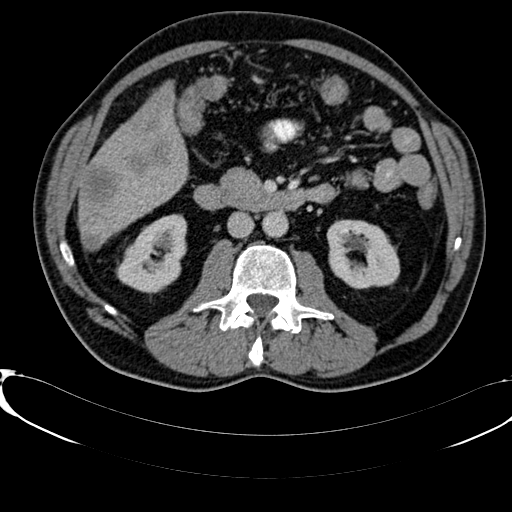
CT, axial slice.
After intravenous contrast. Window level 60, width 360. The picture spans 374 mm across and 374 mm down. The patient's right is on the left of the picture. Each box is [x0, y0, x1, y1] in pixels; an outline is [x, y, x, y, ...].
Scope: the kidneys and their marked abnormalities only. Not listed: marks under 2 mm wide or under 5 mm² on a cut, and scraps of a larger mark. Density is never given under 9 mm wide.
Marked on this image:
Right kidney tissue: outline [171, 215, 182, 215, 181, 216, 188, 223, 188, 233, 186, 234, 185, 239, 186, 252, 181, 260, 181, 272, 179, 273, 178, 278, 162, 292, 157, 293, 141, 292, 135, 287, 126, 285, 118, 277, 120, 264, 123, 262, 123, 259, 125, 258, 126, 249, 131, 244, 134, 243, 138, 235, 144, 230, 145, 227, 150, 226, 156, 220, 161, 219, 164, 216]; the slice crosses its lower third. Left kidney tissue: outline [338, 220, 360, 220, 361, 222, 370, 223, 373, 226, 379, 227, 385, 233, 387, 239, 392, 244, 394, 251, 397, 253, 397, 258, 400, 264, 400, 274, 398, 275, 396, 281, 387, 286, 373, 286, 370, 289, 355, 289, 354, 287, 349, 286, 347, 283, 342, 281, 339, 277, 337, 277, 334, 274, 331, 270, 329, 263, 330, 247, 329, 242, 327, 241, 327, 231, 329, 230, 330, 226, 333, 223, 337, 222]; the slice crosses its lower third.
No focal abnormality is marked in either kidney on this image.